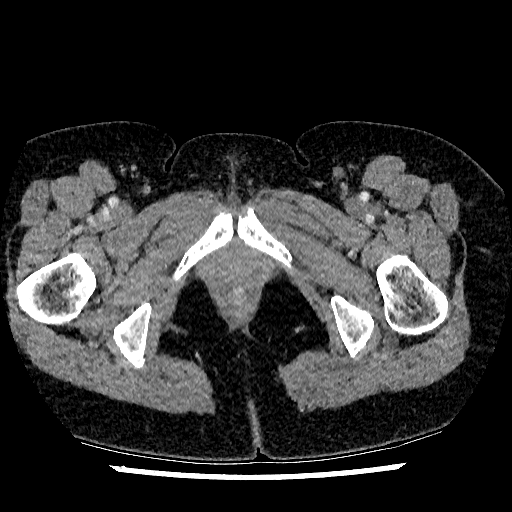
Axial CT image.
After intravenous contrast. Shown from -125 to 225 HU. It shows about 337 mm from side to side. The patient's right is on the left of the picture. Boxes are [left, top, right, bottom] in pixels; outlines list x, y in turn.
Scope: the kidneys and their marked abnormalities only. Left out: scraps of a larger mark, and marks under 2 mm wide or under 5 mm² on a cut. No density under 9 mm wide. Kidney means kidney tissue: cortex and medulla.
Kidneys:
This slice is about 21 cm below the level of the kidneys and shows no kidney.